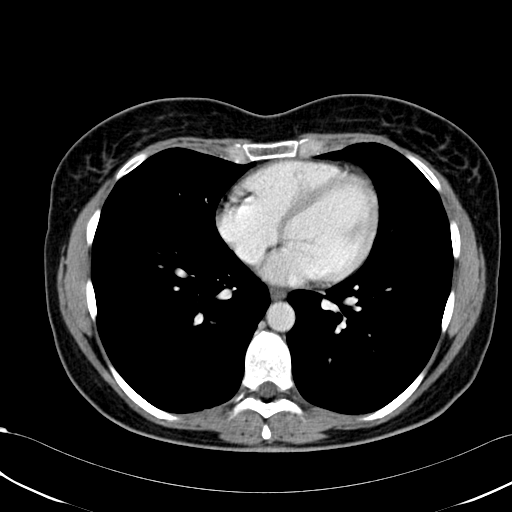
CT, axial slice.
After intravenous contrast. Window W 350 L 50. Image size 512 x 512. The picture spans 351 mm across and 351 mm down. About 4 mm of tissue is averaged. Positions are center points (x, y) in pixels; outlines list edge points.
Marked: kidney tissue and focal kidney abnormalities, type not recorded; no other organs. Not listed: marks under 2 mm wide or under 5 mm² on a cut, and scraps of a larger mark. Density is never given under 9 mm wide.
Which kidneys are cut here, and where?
This slice is roughly 8 cm above the level of the kidneys and shows no kidney.
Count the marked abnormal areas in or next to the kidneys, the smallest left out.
None.